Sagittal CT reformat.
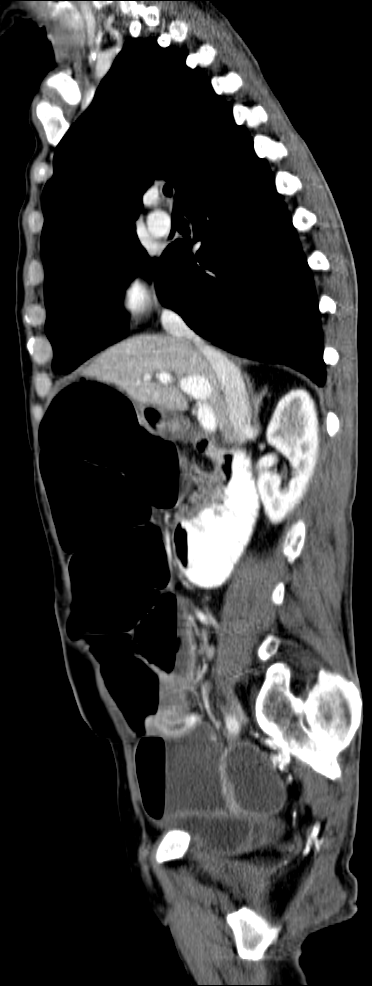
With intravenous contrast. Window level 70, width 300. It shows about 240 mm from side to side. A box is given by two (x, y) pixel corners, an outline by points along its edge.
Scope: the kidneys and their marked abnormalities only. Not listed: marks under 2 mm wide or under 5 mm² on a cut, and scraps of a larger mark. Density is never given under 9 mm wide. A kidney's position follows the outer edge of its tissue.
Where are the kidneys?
Right kidney tissue: outline (295, 387) (304, 388) (313, 400) (317, 416) (319, 449) (314, 471) (310, 477) (303, 496) (291, 508) (286, 517) (281, 522) (275, 523) (271, 521) (267, 515) (260, 497) (258, 480) (261, 473) (264, 471) (276, 473) (280, 478) (280, 488) (282, 490) (285, 490) (296, 474) (296, 470) (287, 458) (278, 451) (272, 444) (268, 443) (267, 440) (267, 431) (282, 397).
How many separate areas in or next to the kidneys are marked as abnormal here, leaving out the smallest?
None.
The right kidney shows no marked focal lesion here.